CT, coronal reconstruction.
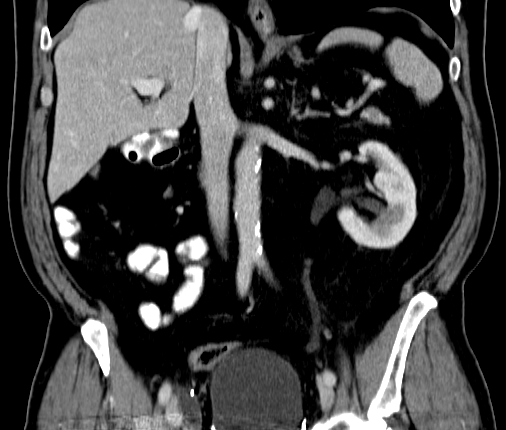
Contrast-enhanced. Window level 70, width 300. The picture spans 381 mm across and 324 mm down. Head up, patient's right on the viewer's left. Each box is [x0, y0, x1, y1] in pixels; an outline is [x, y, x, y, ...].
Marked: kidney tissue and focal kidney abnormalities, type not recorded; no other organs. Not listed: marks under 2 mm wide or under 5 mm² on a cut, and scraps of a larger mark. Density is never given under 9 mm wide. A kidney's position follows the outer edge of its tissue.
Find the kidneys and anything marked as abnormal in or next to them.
The right renal fossa holds no kidney. Left kidney tissue: [337, 139, 418, 251].
No abnormality is recorded in the left kidney on this cut.